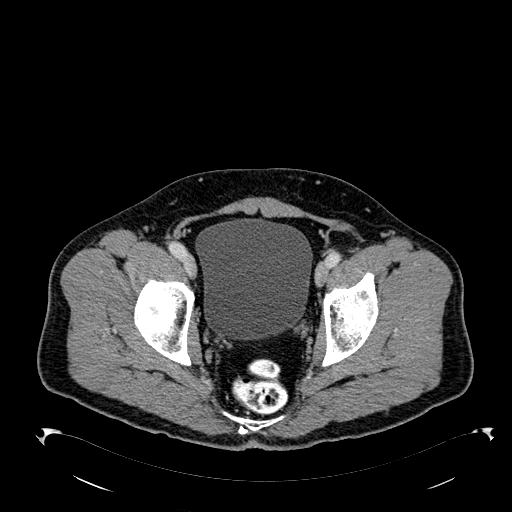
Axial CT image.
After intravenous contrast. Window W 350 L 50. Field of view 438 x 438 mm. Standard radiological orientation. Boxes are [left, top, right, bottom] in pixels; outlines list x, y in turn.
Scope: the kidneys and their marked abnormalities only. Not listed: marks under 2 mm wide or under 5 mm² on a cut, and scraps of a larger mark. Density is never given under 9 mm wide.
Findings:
The slice lies below the level of the kidneys, by roughly 14 cm; no kidney tissue is cut.